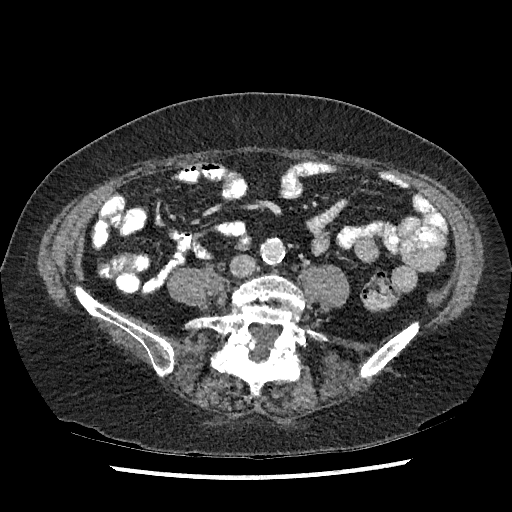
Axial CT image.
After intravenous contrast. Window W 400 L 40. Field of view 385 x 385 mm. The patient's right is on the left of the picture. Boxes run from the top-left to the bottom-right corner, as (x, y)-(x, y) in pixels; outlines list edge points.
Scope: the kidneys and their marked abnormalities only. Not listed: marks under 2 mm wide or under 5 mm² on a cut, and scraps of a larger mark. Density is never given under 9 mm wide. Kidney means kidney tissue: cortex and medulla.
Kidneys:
The slice lies below the level of the kidneys, by roughly 4 cm; no kidney tissue is cut.